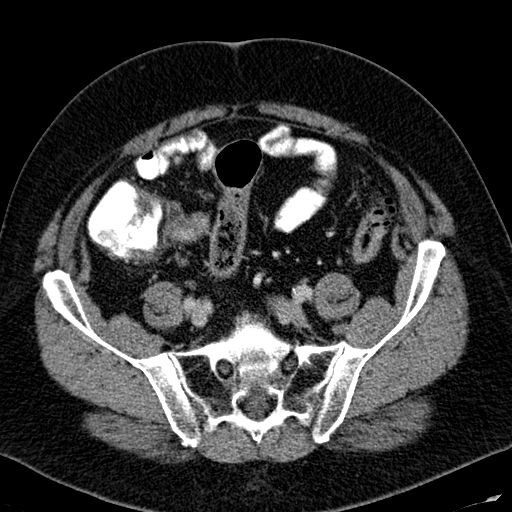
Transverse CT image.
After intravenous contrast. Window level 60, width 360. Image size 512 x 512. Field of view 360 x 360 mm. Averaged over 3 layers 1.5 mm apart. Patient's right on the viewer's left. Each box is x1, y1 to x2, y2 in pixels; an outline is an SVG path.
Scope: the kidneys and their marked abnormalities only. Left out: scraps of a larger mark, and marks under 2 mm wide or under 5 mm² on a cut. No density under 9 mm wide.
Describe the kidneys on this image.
The slice lies below the level of the kidneys, by roughly 9 cm; no kidney tissue is cut.